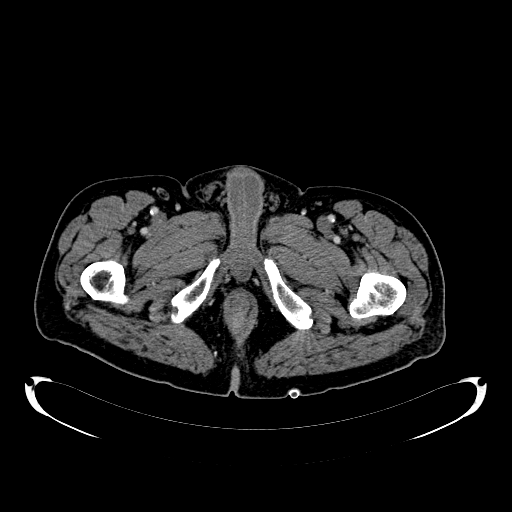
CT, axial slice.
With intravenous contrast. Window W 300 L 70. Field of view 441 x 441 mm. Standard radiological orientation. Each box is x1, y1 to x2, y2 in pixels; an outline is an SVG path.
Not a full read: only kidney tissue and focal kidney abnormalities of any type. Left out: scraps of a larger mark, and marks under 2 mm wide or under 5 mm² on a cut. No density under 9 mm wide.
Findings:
This slice is roughly 18 cm below the level of the kidneys and shows no kidney.